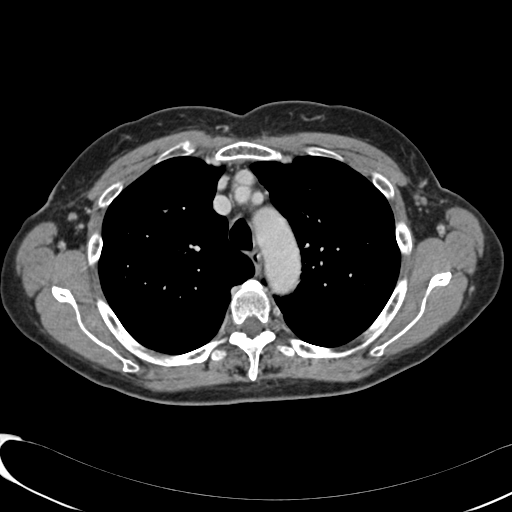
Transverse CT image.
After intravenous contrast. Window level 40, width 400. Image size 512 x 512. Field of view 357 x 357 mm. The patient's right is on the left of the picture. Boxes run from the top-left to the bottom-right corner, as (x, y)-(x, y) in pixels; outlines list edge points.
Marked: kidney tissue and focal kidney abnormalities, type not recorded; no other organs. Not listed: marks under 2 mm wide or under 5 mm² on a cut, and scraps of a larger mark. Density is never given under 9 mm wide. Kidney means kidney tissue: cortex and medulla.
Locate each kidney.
This slice is about 20 cm above the level of the kidneys and shows no kidney.
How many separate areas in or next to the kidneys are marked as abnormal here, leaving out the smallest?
None.